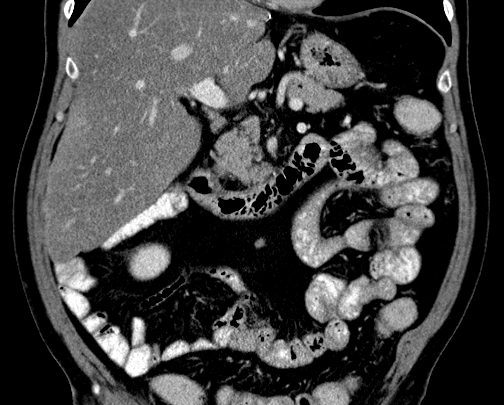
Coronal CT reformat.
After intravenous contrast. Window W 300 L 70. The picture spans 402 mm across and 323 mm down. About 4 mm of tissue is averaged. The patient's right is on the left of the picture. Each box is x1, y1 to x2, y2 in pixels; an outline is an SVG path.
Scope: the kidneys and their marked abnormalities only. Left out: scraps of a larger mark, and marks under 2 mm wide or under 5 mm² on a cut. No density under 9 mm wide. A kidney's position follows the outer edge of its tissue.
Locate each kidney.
Right kidney tissue: outline M151 244L163 246L167 250L168 264L157 276L153 278L146 279L137 278L133 275L130 269V264L133 256L140 248Z. No left kidney on this image.
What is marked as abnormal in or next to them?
No focal abnormality is marked in the right kidney on this image.